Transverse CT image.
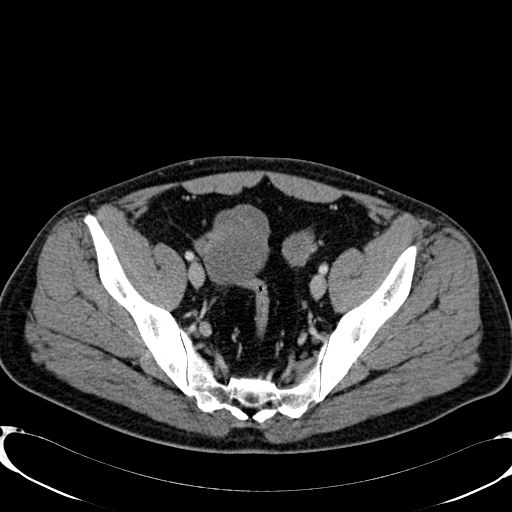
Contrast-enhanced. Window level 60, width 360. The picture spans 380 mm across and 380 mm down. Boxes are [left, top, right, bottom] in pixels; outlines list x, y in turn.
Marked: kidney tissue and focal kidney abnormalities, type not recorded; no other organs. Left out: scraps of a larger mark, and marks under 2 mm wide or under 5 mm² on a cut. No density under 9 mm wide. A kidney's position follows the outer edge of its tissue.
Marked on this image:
No kidney is on this slice, which lies roughly 16 cm below the level of the kidneys.